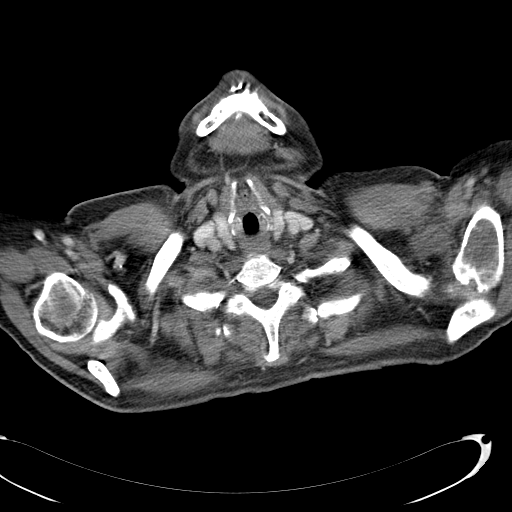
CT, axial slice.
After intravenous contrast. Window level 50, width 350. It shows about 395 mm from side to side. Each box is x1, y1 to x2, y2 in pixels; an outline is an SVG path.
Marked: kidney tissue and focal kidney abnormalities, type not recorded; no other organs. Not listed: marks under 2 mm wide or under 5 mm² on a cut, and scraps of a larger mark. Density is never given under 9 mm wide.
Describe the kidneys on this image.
This slice is roughly 25 cm above the level of the kidneys and shows no kidney.